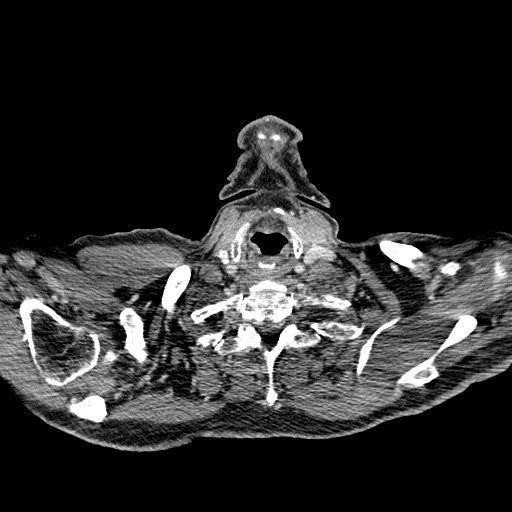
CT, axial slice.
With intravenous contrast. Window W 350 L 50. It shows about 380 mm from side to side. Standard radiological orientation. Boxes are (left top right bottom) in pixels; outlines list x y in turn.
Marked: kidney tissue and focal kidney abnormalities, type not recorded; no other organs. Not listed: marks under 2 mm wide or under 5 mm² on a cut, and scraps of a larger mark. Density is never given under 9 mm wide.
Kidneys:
No kidney is on this slice, which lies roughly 28 cm above the level of the kidney.